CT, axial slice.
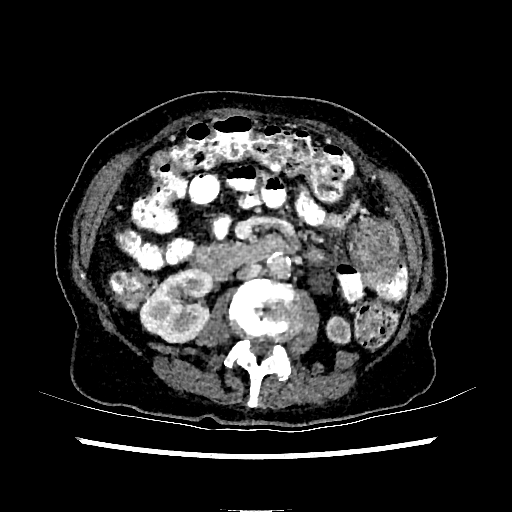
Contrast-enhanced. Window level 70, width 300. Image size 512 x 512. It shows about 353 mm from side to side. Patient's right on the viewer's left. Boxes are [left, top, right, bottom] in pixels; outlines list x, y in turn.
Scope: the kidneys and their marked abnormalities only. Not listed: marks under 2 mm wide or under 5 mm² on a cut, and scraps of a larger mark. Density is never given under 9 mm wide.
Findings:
Right kidney [138, 269, 214, 344]. Left kidney [325, 316, 351, 345]; the slice crosses its lower pole.
No focal abnormality is marked in either kidney on this image.